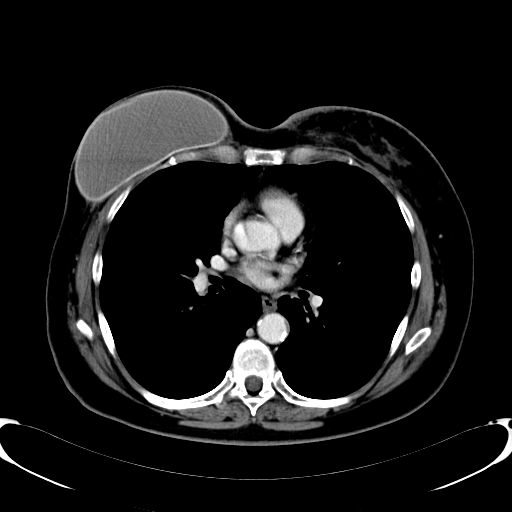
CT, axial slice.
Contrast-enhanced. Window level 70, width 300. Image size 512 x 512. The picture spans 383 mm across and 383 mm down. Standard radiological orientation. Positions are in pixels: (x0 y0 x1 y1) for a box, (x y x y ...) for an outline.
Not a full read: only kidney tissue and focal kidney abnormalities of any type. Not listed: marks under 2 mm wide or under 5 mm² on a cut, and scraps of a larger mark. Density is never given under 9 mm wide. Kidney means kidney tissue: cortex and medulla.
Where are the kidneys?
No kidney is on this slice, which lies roughly 13 cm above the level of the kidneys.
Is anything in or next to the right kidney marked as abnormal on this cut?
No.
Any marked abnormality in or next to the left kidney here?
No.